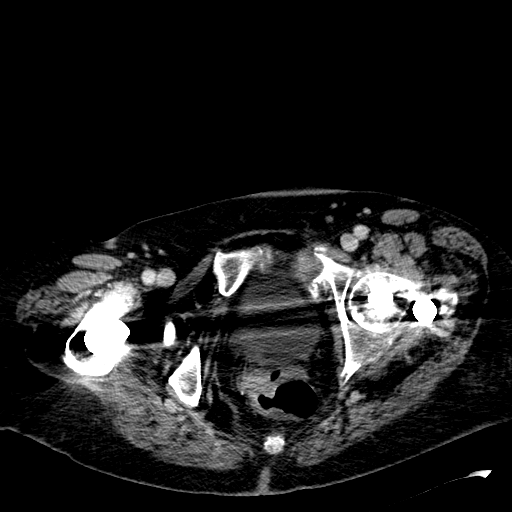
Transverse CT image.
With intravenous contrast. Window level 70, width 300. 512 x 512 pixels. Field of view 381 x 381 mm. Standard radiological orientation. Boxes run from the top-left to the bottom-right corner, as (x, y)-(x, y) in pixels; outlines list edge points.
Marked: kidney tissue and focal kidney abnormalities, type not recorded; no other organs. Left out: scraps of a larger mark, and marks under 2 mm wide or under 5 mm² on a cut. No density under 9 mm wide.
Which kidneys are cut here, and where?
This slice is roughly 15 cm below the level of the kidneys and shows no kidney.
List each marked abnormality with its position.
None.